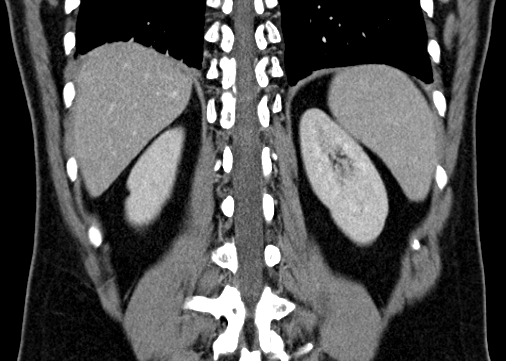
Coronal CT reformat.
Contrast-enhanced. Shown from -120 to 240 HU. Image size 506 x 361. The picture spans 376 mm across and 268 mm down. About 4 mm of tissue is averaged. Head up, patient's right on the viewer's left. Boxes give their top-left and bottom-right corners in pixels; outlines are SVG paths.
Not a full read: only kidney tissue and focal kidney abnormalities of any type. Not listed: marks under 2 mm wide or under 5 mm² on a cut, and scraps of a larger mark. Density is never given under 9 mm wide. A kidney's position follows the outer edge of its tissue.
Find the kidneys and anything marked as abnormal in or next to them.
Right kidney tissue: outline M171 131H176L182 136V148L180 151L177 170L173 184L159 212L152 218L149 223L140 226L131 221L125 211L127 199L131 193L128 183L137 162L161 136Z. Left kidney tissue: outline M312 108H316L325 113L362 149L380 176L381 182L387 194L388 212L383 229L377 237L371 242H356L345 234L332 216L328 208L313 189L305 168L301 148V119L303 115L309 109Z.
No abnormality is recorded in either kidney on this cut.